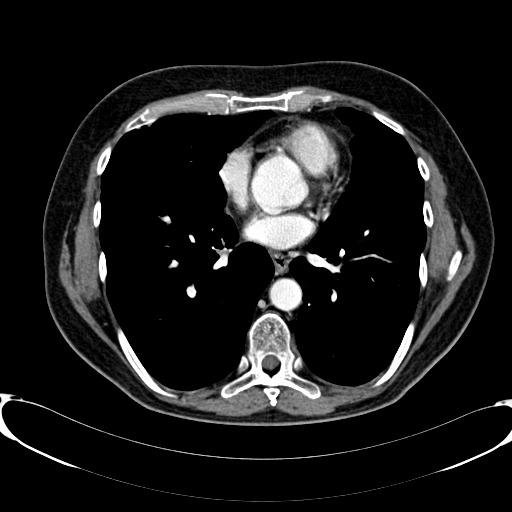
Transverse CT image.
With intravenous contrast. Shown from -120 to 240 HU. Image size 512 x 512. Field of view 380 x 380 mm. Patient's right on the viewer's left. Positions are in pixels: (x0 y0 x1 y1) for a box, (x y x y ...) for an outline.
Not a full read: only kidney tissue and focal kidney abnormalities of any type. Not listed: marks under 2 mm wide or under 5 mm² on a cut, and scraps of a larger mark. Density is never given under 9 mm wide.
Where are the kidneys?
This slice is roughly 14 cm above the level of the kidneys and shows no kidney.
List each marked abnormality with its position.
None.